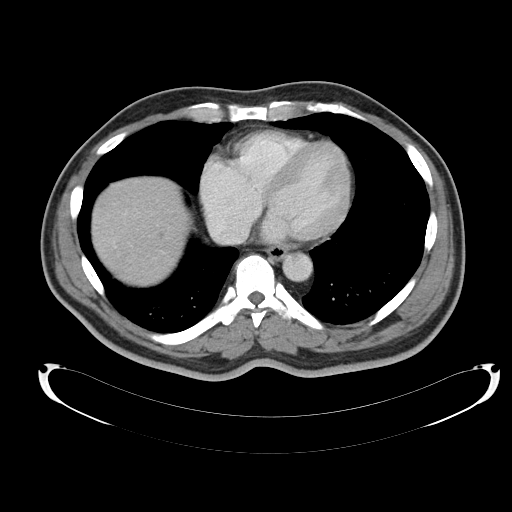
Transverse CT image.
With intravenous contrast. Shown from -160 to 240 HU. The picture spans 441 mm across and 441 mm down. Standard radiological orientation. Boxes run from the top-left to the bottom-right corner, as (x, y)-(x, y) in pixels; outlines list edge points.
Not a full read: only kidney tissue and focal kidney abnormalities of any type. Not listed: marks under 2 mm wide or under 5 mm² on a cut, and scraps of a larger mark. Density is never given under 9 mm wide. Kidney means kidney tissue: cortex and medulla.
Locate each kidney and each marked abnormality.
The slice lies above the level of the kidneys, by about 7 cm; no kidney tissue is cut.